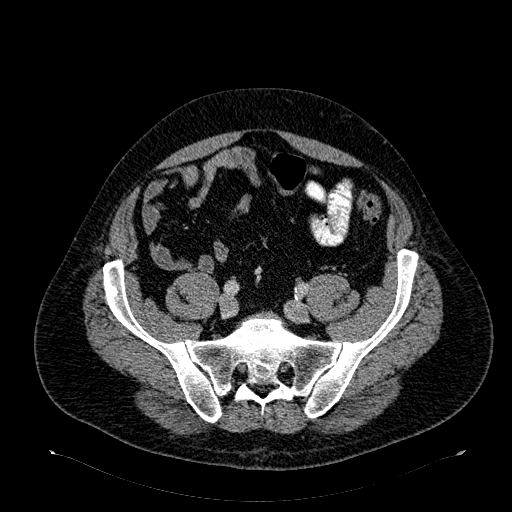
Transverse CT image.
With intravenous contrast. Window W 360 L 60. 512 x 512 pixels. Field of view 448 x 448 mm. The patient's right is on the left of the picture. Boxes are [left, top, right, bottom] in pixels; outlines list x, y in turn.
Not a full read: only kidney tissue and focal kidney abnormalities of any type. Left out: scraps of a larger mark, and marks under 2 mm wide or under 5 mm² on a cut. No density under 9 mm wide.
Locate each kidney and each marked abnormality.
This slice is about 10 cm below the level of the kidneys and shows no kidney.